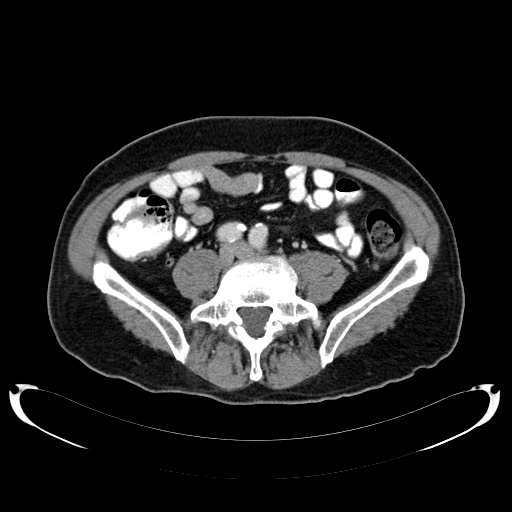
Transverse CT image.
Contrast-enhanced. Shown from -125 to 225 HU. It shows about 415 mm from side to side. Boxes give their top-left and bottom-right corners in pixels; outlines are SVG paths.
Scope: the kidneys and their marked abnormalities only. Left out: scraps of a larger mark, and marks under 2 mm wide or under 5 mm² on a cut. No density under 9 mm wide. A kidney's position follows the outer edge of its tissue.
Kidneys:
No kidney is on this slice, which lies roughly 5 cm below the level of the kidneys.